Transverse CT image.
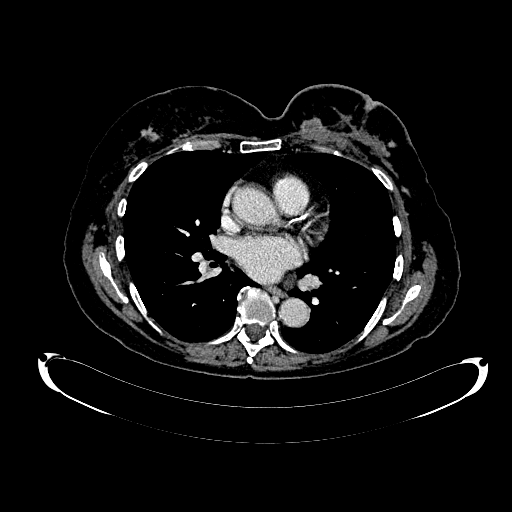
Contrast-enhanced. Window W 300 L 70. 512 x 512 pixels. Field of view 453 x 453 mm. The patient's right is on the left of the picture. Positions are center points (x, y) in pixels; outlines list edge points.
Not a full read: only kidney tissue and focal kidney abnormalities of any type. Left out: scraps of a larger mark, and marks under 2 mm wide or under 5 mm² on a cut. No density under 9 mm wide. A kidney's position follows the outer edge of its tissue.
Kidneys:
No kidney is on this slice, which lies roughly 13 cm above the level of the kidneys.